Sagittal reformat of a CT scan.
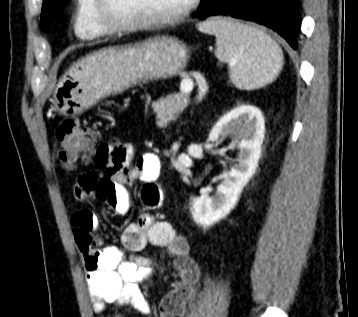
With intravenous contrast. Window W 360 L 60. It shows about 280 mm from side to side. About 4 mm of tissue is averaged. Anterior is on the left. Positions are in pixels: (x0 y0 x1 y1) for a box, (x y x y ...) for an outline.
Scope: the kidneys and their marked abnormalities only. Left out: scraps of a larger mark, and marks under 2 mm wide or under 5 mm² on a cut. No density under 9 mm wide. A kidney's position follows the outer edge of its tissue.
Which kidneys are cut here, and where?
The left renal parenchyma is at (188 102 267 230).
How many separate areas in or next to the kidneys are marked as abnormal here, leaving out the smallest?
None.
No focal abnormality is recorded in the left kidney on this cut.